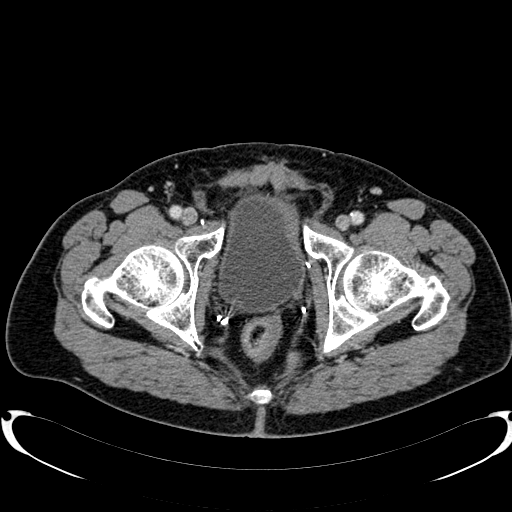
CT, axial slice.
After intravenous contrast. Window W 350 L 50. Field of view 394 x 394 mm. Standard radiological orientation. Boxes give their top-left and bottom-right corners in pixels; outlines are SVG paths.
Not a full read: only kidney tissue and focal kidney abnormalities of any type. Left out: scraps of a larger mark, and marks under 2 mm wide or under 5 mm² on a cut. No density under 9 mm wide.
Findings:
This slice is about 18 cm below the level of the kidneys and shows no kidney.